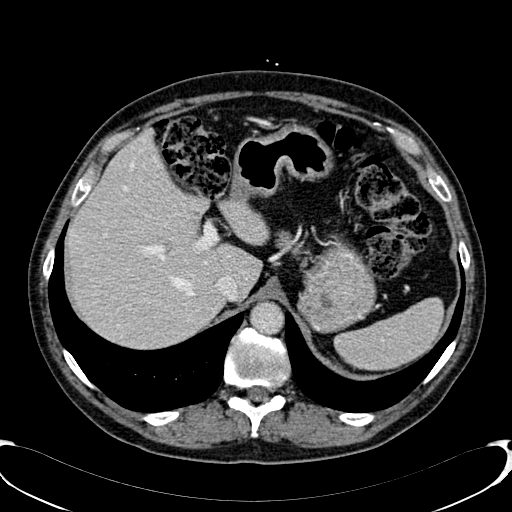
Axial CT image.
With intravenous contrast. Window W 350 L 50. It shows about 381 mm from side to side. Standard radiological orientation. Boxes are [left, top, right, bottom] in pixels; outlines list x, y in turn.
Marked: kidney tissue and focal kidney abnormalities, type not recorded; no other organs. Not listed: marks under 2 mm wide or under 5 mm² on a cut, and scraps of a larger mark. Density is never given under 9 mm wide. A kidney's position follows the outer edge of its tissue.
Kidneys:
No kidney is on this slice, which lies roughly 3 cm above the level of the kidneys.